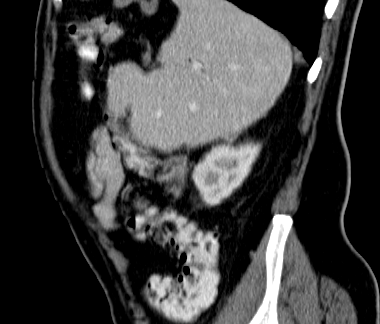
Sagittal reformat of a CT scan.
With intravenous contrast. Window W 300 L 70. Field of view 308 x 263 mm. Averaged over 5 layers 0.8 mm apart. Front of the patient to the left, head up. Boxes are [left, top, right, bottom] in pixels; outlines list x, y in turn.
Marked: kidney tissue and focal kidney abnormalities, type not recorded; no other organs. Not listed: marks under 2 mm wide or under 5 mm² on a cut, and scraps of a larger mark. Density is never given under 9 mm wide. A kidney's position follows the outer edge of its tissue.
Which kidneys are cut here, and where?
Left kidney tissue: [191, 140, 262, 208].
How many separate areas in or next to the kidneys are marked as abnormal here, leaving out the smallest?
None to list on this cut.